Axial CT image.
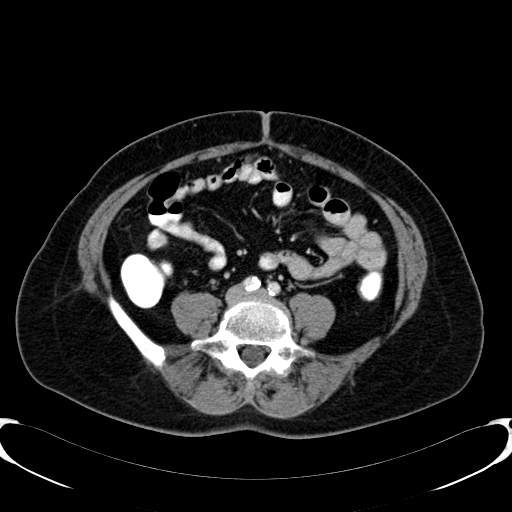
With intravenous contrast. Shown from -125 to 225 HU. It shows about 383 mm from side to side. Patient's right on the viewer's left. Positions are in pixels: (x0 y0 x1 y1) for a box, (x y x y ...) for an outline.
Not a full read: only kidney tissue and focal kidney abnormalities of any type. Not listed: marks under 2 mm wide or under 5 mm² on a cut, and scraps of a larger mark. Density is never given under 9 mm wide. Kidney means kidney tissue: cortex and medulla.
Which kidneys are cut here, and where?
The slice lies below the level of the kidneys, by roughly 3 cm; no kidney tissue is cut.
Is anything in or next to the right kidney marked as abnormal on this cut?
No.
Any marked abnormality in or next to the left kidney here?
No.